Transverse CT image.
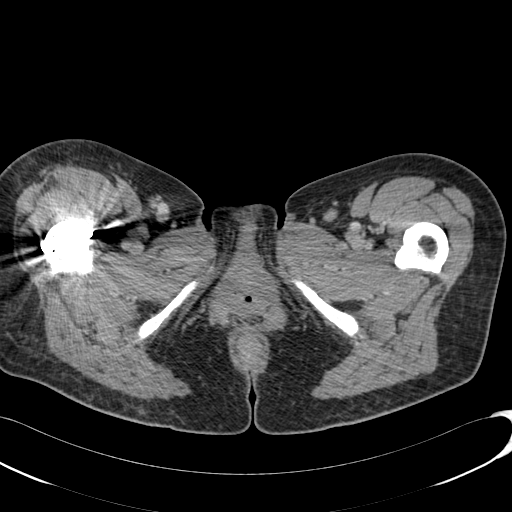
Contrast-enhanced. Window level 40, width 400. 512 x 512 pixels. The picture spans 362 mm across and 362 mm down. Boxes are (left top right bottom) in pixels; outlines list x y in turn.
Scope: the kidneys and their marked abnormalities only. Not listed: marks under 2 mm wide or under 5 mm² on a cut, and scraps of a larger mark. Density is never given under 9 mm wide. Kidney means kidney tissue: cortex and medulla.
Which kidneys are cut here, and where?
This slice is roughly 26 cm below the level of the kidneys and shows no kidney.
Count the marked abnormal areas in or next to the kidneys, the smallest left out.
None.